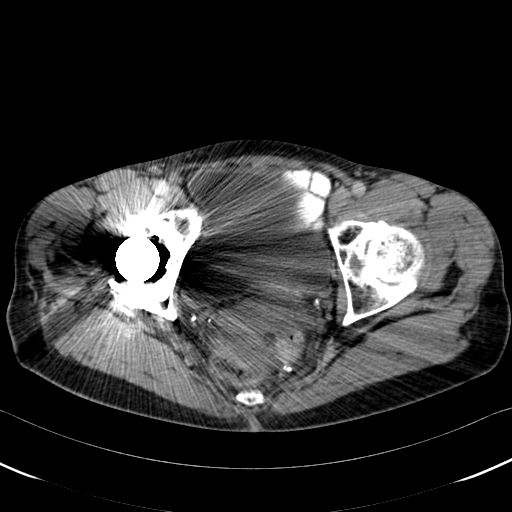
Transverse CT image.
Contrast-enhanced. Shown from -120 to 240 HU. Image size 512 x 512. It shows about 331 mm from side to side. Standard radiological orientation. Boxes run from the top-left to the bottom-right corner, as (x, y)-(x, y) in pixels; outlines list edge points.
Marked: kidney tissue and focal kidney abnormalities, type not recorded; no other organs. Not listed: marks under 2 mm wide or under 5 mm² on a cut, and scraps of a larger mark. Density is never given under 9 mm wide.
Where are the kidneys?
The slice lies below the level of the kidneys, by about 9 cm; no kidney tissue is cut.
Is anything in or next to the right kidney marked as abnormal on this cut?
No.
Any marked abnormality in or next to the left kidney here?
No.